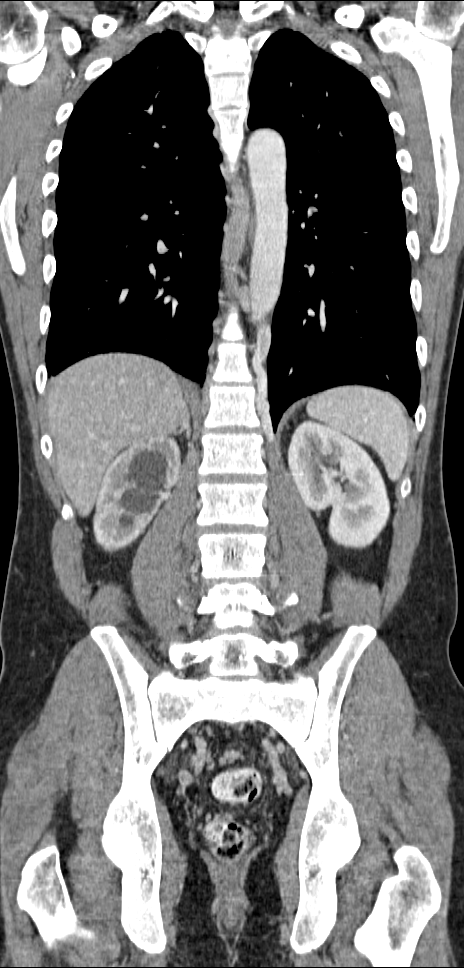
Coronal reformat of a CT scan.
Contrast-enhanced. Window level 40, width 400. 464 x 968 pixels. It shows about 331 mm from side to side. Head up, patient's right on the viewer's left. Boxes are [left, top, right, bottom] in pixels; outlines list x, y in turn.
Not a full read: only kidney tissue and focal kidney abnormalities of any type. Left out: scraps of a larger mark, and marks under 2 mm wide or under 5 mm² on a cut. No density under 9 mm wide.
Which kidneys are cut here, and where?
Right kidney tissue: outline [159, 436, 168, 436, 170, 438, 173, 438, 179, 447, 180, 467, 178, 479, 175, 484, 166, 483, 166, 472, 163, 466, 166, 463, 165, 460, 161, 459, 156, 452, 140, 452, 135, 455, 135, 458, 130, 464, 128, 472, 129, 477, 132, 481, 132, 486, 131, 490, 126, 490, 124, 492, 124, 506, 127, 511, 130, 511, 132, 513, 136, 513, 138, 511, 147, 511, 154, 507, 156, 510, 155, 515, 152, 517, 152, 520, 144, 532, 130, 545, 124, 549, 104, 549, 96, 541, 93, 520, 96, 514, 96, 507, 100, 488, 104, 482, 106, 471, 113, 461, 130, 446, 146, 438, 157, 438]. Left kidney tissue: outline [305, 421, 312, 421, 314, 423, 325, 425, 331, 429, 339, 431, 352, 440, 354, 440, 365, 450, 371, 460, 377, 466, 384, 480, 385, 489, 389, 501, 389, 516, 384, 528, 378, 536, 369, 545, 365, 547, 347, 547, 345, 545, 341, 545, 338, 543, 332, 537, 329, 530, 330, 516, 332, 514, 333, 509, 331, 507, 327, 507, 323, 511, 312, 511, 306, 505, 298, 490, 297, 483, 292, 477, 291, 470, 288, 465, 288, 457, 289, 448, 291, 445, 291, 440, 294, 431, 301, 423].
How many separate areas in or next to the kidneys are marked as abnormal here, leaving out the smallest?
None.
No abnormality is recorded in either kidney on this cut.